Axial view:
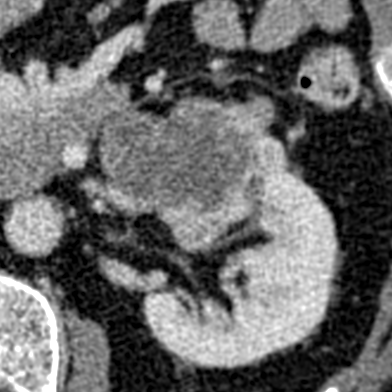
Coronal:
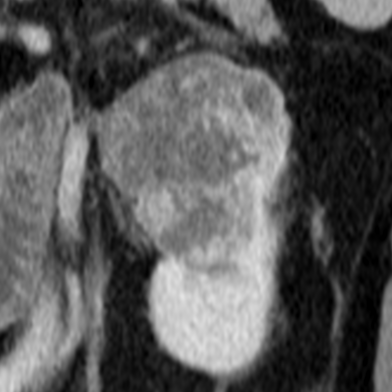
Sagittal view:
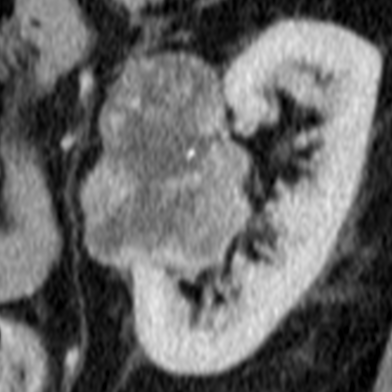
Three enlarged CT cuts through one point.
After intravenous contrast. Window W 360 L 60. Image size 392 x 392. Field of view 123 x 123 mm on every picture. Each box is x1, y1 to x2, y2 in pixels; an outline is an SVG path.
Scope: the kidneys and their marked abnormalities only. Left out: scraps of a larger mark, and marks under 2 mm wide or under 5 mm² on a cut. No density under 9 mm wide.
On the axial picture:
Left kidney tissue: outline M283 168L297 180L305 183L324 202L334 220V226L336 228V267L331 280V294L322 317L314 330L309 332L297 344L250 363L243 365H199L180 358L170 351L149 327L142 311V299L175 297L179 301L187 302L193 311H199L206 304H217L219 306H230L234 304L239 297L236 289V278L239 273L237 254L242 247L256 244L265 235L260 222L253 215L255 204L260 198V193L265 183L273 180Z, cut through its mid portion.
| Finding | Site and notes | Size | Density | Location |
|---|---|---|---|---|
| abnormality, left kidney | anteromedial part | 60 mm | attenuation near 65 HU, lower than the kidney tissue beside it (about 145 HU) | outline M191 97H204L208 100H215L221 104L229 105L232 108L239 107L244 102H249L259 97H266L272 101V112L274 114L272 123L267 128V133L280 142L286 152V163L283 169L274 180H270L265 184L253 213L239 221H231L221 235L215 237L212 242L204 247H183L177 241L175 232L159 216L152 214H128L115 208L109 202L104 190V172L99 156L101 129L106 124V119L113 112L132 107L155 114L163 119H167L172 115L177 105Z |
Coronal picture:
Left kidney tissue: outline M280 167L284 168V177L280 191L270 206V229L274 258V289L271 307L265 320L267 341L238 371L217 372L188 365L157 337L150 309L155 266L157 264L188 265L196 270L231 269L240 259L257 225L260 210L259 206L253 202L254 195L260 186Z.
| Finding | Site and notes | Size | Density | Location |
|---|---|---|---|---|
| abnormality, left kidney | medial part | 70 mm | - | outline M200 53L226 55L248 69L262 70L278 85L283 99V110L291 118V138L287 144V149L282 155L284 164L256 194L253 200L260 205L258 225L240 261L231 270H192L188 266L159 264L160 259L139 226L134 209L105 176L100 159V148L96 143V128L90 117L91 113L103 112L115 107L118 104L119 97L123 93L128 92L146 74L157 69L173 56Z |
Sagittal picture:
Left kidney tissue: outline M284 17H311L343 27L347 31L361 36L377 52L380 58L381 73L377 85L372 129L357 194L345 211L340 229L325 265L319 271L314 281L262 342L236 364L218 374L208 376H181L173 374L157 364L139 339L135 325V300L133 295L135 271L140 269L173 271L185 291L188 311L197 317L208 316L227 298L230 281L253 264L277 235V215L280 196L290 185L300 184L303 181L304 175L310 166L313 148L319 139L317 133L320 124V107L318 96L313 89L267 87L264 91L268 97V118L263 122L252 120L242 112H226L224 102L218 92L219 81L227 75L228 71L243 53L264 32Z.
| Finding | Site and notes | Size | Density | Location |
|---|---|---|---|---|
| abnormality, left kidney | anterior part | 75 mm | - | outline M167 52L188 53L200 56L219 79V91L225 103V131L223 134L227 140L234 141L246 147L249 151L247 175L243 186L249 203V217L243 228L230 243L223 264L208 266L203 270H138L134 273L133 282L125 284L113 271L101 265L83 244L86 211L83 202L82 186L86 176L102 156V142L104 138L100 129V119L105 109L110 85L119 75L120 72L118 66L122 61L133 55H161Z |
Axial x1=97 y1=95 x2=288 y2=249, coronal x1=88 y1=51 x2=293 y2=272 and sagittal x1=80 y1=50 x2=251 y2=286 show the same abnormality: left kidney, anterior part, from the lower pole to the upper pole, 63 x 52 x 73 mm (transverse x AP x craniocaudal).